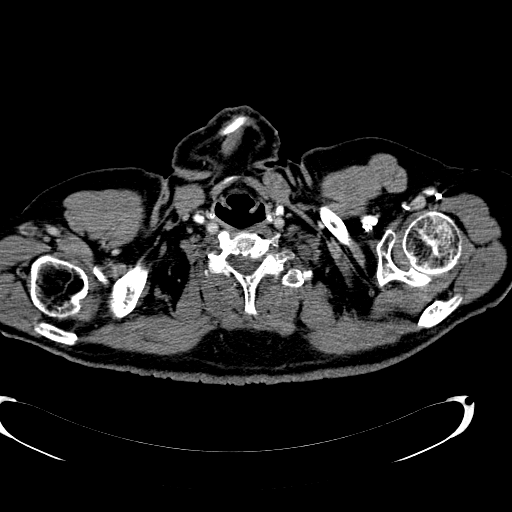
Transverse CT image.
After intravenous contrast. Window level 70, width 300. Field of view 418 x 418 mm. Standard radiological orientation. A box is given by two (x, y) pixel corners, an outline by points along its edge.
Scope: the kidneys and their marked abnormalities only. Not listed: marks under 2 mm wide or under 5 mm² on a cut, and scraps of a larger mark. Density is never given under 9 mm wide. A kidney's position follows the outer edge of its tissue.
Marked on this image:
This slice is roughly 29 cm above the level of the kidneys and shows no kidney.